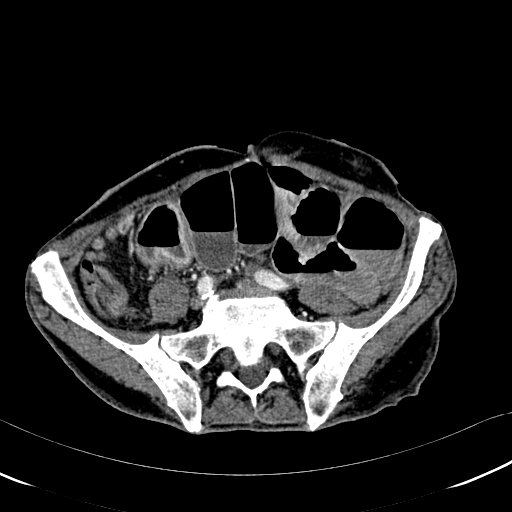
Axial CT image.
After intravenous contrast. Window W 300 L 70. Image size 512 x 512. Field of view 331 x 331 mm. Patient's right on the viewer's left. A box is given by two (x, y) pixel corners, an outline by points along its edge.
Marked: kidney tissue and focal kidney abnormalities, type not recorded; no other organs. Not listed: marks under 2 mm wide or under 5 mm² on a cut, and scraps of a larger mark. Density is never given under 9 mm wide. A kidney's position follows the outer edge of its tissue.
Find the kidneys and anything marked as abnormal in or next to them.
No kidney is on this slice, which lies roughly 10 cm below the level of the kidneys.